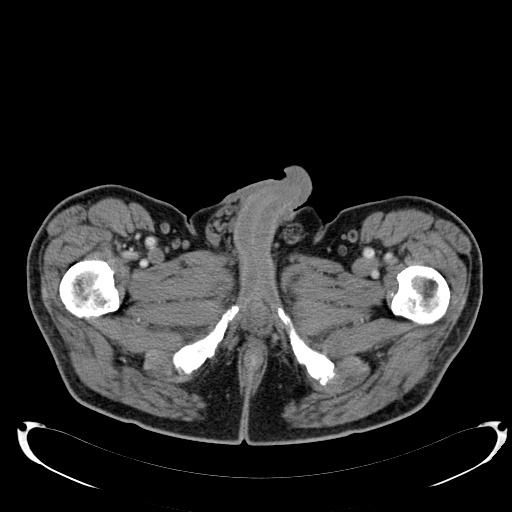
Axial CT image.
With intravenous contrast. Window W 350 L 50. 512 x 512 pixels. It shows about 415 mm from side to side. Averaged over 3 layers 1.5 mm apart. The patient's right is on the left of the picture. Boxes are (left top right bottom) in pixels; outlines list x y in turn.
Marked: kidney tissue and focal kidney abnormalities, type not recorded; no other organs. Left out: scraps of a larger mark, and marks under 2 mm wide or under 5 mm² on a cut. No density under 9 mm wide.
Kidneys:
This slice is about 23 cm below the level of the kidneys and shows no kidney.